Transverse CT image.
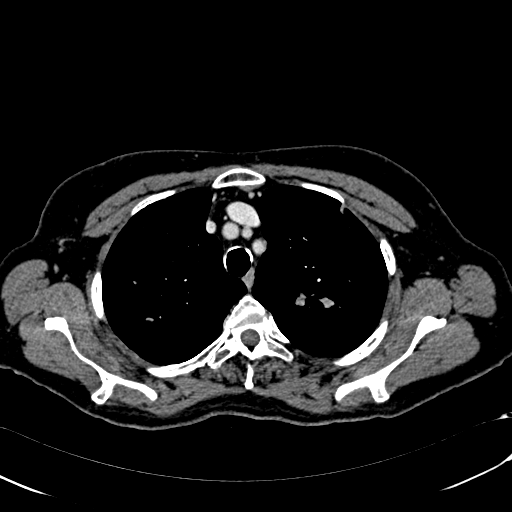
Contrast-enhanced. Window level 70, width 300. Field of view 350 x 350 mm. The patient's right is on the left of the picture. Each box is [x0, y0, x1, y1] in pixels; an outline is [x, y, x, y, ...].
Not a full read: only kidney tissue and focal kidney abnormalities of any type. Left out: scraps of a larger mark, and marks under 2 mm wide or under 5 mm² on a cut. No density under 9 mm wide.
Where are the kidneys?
No kidney is on this slice, which lies about 22 cm above the level of the kidneys.
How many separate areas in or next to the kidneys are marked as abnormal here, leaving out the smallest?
None.